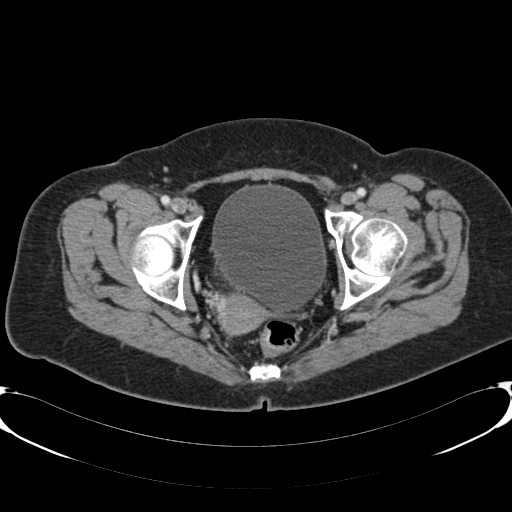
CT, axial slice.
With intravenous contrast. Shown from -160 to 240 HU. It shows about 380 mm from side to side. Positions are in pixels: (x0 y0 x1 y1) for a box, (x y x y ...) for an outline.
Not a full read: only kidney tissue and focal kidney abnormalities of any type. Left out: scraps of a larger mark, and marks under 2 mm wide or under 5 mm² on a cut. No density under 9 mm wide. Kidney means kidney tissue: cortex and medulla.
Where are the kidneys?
This slice is roughly 14 cm below the level of the kidney and shows no kidney.
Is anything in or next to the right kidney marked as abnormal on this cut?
No.
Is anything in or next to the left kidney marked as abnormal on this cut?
No.